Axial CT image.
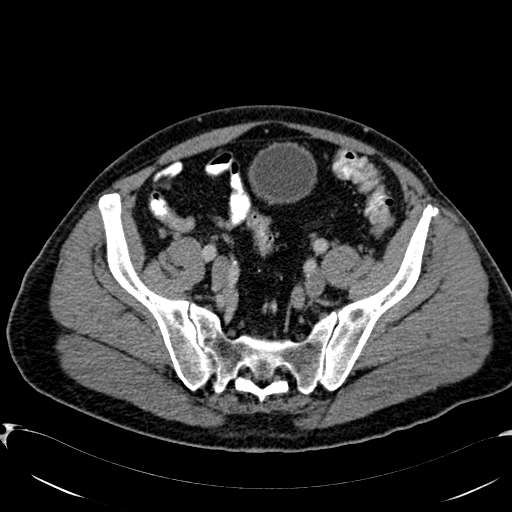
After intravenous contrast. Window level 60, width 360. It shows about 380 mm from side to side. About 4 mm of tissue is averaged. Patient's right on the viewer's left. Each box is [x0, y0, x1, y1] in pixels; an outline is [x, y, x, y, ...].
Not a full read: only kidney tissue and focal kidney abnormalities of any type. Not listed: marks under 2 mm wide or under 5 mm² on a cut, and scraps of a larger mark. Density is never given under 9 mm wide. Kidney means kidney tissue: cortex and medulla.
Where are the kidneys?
This slice is roughly 11 cm below the level of the kidney and shows no kidney.
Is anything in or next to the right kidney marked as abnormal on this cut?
No.
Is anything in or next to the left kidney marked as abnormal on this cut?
No.